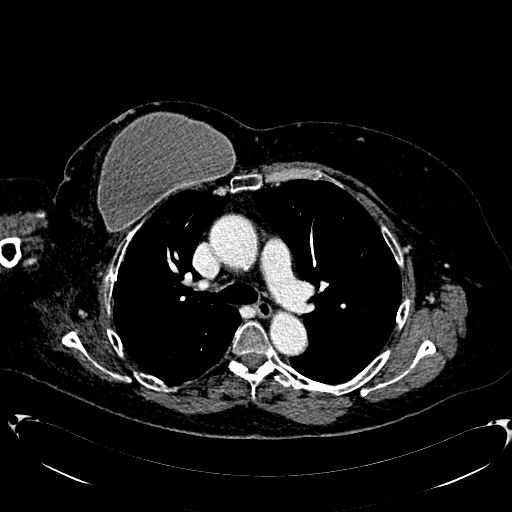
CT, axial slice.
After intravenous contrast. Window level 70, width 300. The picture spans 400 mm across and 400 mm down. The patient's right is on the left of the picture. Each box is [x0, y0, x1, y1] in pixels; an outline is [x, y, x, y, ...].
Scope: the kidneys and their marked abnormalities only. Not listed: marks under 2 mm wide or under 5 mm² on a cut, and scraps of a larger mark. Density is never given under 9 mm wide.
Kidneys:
No kidney is on this slice, which lies roughly 17 cm above the level of the kidneys.